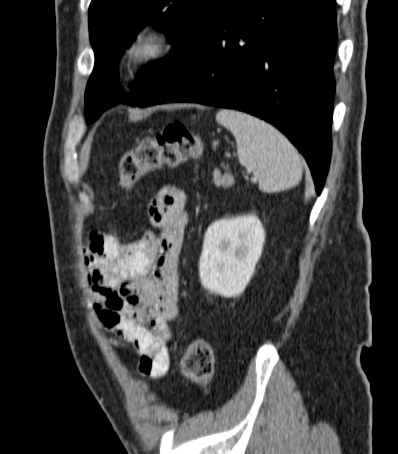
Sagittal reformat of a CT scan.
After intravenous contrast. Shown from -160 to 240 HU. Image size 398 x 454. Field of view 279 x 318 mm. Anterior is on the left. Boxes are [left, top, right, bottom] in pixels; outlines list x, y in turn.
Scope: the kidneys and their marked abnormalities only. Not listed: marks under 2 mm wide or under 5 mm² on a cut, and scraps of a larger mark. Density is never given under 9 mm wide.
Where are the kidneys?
Left kidney tissue: outline [242, 214, 254, 214, 261, 221, 266, 232, 266, 241, 264, 243, 263, 254, 259, 260, 254, 276, 240, 297, 217, 297, 211, 293, 206, 293, 202, 287, 199, 276, 199, 259, 202, 253, 204, 234, 209, 225, 215, 220, 219, 220, 225, 216, 241, 216].
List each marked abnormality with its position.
The left kidney shows no marked focal abnormality here.